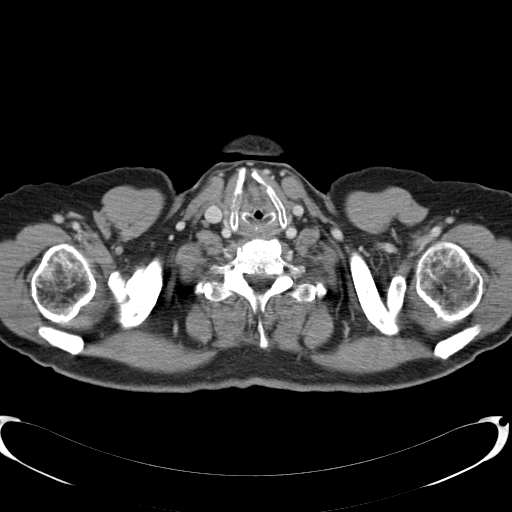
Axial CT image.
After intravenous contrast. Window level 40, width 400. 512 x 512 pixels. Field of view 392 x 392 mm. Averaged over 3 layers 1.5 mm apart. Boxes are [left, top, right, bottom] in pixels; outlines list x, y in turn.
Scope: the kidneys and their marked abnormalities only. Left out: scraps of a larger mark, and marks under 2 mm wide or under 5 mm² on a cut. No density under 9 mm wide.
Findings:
This slice is roughly 28 cm above the level of the kidneys and shows no kidney.